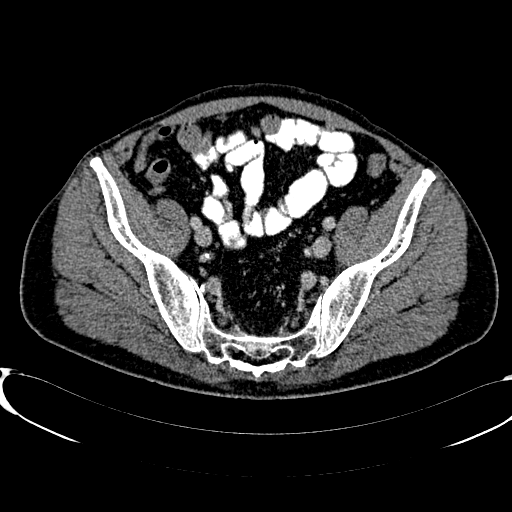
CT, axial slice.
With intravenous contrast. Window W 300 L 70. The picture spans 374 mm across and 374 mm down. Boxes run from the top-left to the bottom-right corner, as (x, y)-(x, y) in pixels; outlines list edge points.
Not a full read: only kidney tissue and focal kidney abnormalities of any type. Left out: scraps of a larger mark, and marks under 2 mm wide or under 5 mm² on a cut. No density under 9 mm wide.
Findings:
This slice is roughly 12 cm below the level of the kidneys and shows no kidney.